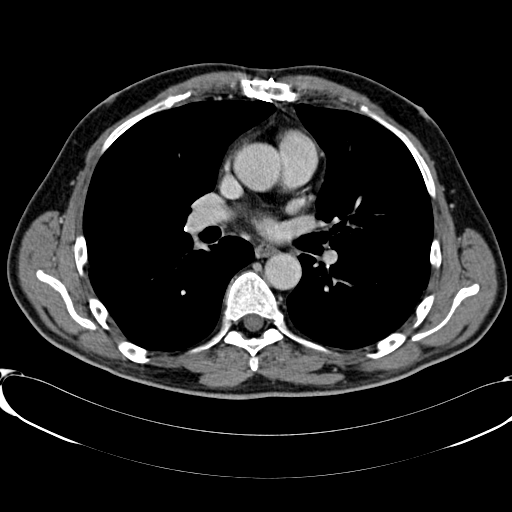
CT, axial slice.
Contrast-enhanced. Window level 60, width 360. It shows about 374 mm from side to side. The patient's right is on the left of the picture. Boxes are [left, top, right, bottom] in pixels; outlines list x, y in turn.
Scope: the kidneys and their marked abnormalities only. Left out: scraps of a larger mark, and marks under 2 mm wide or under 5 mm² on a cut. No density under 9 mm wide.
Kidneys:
The slice lies above the level of the kidneys, by about 13 cm; no kidney tissue is cut.